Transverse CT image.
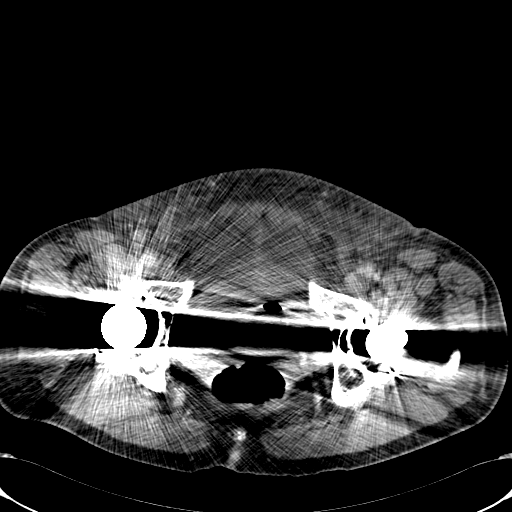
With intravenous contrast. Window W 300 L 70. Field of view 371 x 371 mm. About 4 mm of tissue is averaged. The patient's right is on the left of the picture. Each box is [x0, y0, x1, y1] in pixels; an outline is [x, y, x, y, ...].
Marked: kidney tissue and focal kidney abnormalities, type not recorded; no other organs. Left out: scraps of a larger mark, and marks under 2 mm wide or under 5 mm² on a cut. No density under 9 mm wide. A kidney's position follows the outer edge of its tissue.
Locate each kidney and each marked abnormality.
The slice lies below the level of the kidneys, by roughly 16 cm; no kidney tissue is cut.